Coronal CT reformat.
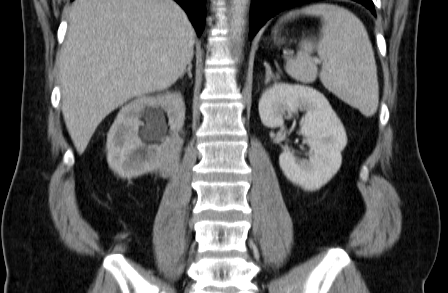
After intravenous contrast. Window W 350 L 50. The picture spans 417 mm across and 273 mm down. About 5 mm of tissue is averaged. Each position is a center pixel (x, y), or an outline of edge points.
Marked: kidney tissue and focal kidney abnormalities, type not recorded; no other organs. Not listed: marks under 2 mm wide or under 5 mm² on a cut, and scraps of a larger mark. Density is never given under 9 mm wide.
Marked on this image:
Right kidney tissue: outline (167, 92) (176, 92) (180, 95) (183, 101) (184, 119) (180, 131) (181, 135) (179, 137) (173, 138) (159, 152) (159, 156) (156, 158) (156, 166) (159, 174) (153, 172) (148, 172) (132, 179) (121, 177) (115, 170) (110, 167) (107, 155) (107, 137) (109, 130) (113, 125) (117, 115) (123, 107) (136, 98) (143, 96) (156, 96). Left kidney tissue: outline (280, 84) (306, 85) (319, 92) (323, 95) (333, 109) (346, 132) (346, 145) (341, 152) (342, 162) (338, 171) (331, 179) (317, 190) (306, 189) (293, 182) (283, 172) (281, 162) (279, 160) (281, 153) (284, 150) (289, 150) (298, 155) (311, 150) (301, 134) (297, 131) (299, 128) (302, 114) (299, 113) (297, 115) (289, 116) (285, 121) (284, 127) (273, 128) (266, 126) (259, 114) (259, 105) (264, 93) (270, 88).
| Finding | Site and notes | Size | Density | Location |
|---|---|---|---|---|
| abnormality, right kidney | medial part | 38 mm | attenuation near 70 HU, similar to the adjacent parenchyma (55 HU) | center (168, 155) |
The left kidney shows no marked abnormality here.